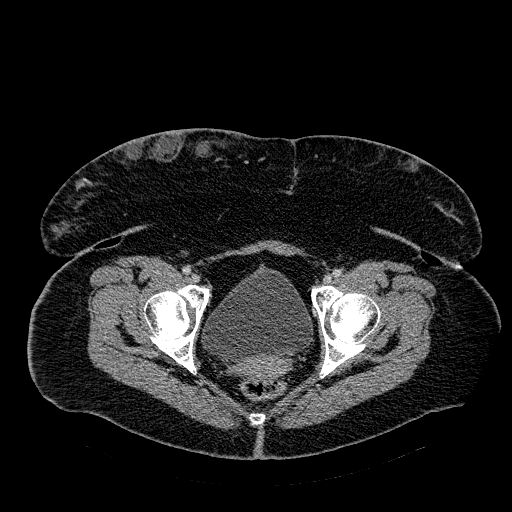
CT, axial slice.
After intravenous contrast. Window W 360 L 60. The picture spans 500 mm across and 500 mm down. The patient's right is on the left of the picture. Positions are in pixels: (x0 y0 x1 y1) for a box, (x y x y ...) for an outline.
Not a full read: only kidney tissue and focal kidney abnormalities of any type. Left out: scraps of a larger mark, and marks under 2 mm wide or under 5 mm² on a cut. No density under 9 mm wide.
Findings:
No kidney is on this slice, which lies about 20 cm below the level of the kidneys.